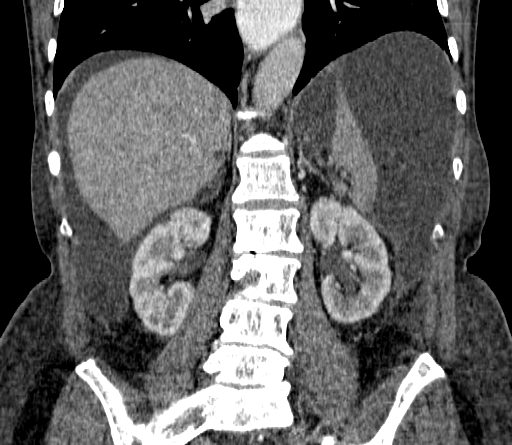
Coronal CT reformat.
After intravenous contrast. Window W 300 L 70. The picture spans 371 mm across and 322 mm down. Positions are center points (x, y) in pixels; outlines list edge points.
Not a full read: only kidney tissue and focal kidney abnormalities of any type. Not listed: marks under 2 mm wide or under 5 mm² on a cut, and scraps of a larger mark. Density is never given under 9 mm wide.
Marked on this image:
Right kidney tissue: outline (186, 207) (191, 209) (198, 209) (208, 215) (210, 218) (210, 233) (203, 246) (195, 250) (192, 255) (189, 255) (178, 263) (176, 263) (166, 275) (163, 275) (161, 277) (160, 284) (166, 290) (178, 280) (183, 279) (193, 284) (193, 292) (189, 301) (188, 310) (185, 314) (182, 325) (177, 333) (171, 337) (159, 337) (155, 333) (152, 333) (146, 329) (141, 321) (141, 318) (138, 316) (134, 308) (134, 302) (132, 300) (131, 293) (129, 290) (132, 272) (132, 259) (134, 257) (135, 251) (139, 243) (144, 239) (146, 234) (153, 226) (159, 222) (165, 221) (172, 213) (178, 209) (184, 209). Left kidney tissue: outline (319, 199) (322, 201) (324, 199) (334, 199) (345, 207) (352, 209) (375, 228) (382, 240) (383, 247) (390, 267) (391, 283) (388, 287) (387, 294) (384, 300) (376, 311) (372, 315) (366, 317) (358, 323) (340, 323) (337, 321) (329, 313) (321, 292) (324, 278) (326, 275) (332, 275) (336, 278) (339, 290) (341, 292) (348, 284) (352, 284) (357, 292) (358, 292) (360, 289) (358, 286) (357, 277) (355, 275) (351, 275) (357, 270) (357, 258) (355, 254) (351, 250) (343, 246) (340, 246) (340, 242) (336, 236) (334, 238) (334, 241) (327, 246) (327, 248) (321, 248) (312, 234) (311, 212) (313, 210) (315, 203).
No focal lesion is recorded in either kidney on this cut.